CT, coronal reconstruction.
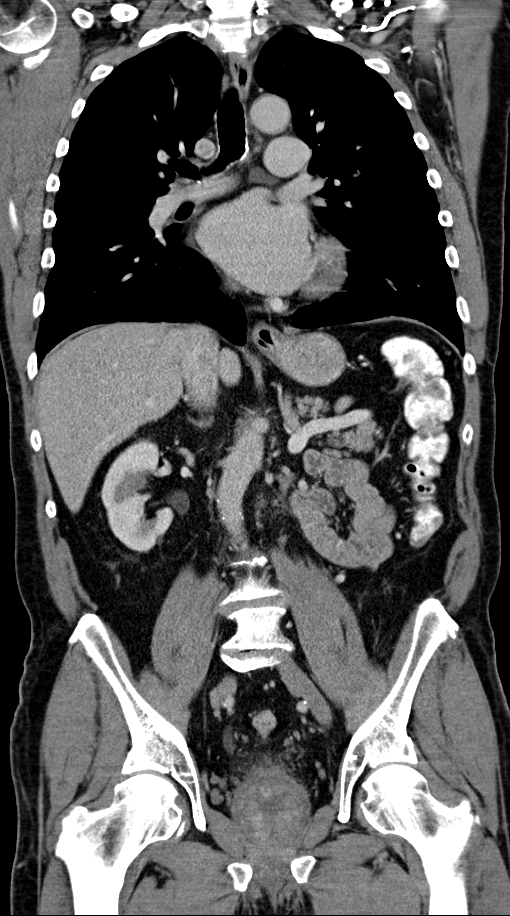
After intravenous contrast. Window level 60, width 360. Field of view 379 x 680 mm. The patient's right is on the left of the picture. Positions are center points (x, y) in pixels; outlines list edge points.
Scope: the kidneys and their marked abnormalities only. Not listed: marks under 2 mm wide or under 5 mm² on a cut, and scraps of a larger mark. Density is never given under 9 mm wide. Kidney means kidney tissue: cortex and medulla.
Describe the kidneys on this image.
Right kidney tissue: outline (143, 441) (153, 443) (156, 445) (158, 450) (158, 460) (156, 468) (153, 472) (149, 473) (145, 477) (137, 488) (137, 491) (141, 498) (141, 506) (144, 511) (144, 517) (147, 521) (150, 522) (156, 517) (159, 510) (169, 509) (172, 513) (172, 521) (169, 528) (158, 539) (152, 549) (148, 551) (134, 551) (127, 547) (115, 535) (112, 530) (109, 523) (107, 510) (103, 503) (102, 489) (107, 473) (119, 455) (132, 445). The left kidney is not seen on this cut.
No focal abnormality is marked in the right kidney on this image.